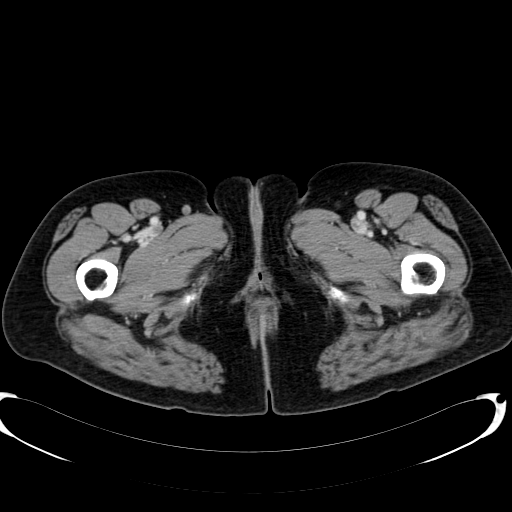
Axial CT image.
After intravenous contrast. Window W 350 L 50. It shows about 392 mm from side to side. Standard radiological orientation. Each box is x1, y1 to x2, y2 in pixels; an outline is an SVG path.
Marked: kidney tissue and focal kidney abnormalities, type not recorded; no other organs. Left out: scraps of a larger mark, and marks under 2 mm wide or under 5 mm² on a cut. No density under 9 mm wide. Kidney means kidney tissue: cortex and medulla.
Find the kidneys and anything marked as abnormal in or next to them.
No kidney is on this slice, which lies roughly 23 cm below the level of the kidneys.